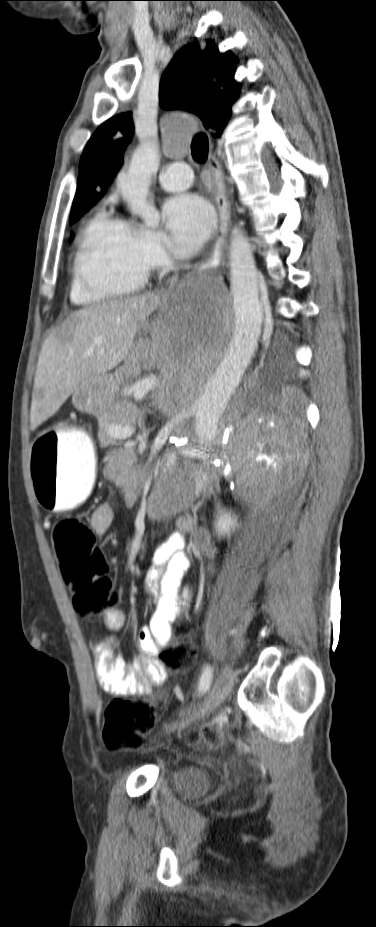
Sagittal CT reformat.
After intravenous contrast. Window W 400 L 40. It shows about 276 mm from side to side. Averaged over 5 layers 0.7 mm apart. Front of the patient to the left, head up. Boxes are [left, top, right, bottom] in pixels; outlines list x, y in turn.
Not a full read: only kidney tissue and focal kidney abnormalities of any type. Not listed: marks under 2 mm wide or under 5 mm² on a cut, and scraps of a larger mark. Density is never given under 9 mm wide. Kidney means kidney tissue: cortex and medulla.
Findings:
Left kidney tissue: outline [221, 514, 231, 514, 236, 518, 234, 522, 234, 526, 231, 528, 228, 533, 225, 534, 220, 534, 218, 532, 217, 527, 218, 520, 220, 518, 218, 515].
The left kidney shows no marked lesion here.